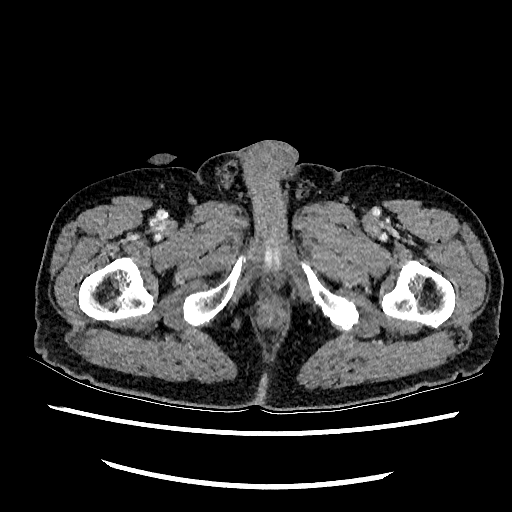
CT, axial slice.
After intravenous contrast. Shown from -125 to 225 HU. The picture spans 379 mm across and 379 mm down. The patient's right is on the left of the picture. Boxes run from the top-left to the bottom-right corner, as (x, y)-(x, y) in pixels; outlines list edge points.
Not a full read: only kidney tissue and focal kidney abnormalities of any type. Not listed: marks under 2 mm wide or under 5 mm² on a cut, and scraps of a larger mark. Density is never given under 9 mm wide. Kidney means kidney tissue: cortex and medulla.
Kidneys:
No kidney is on this slice, which lies about 24 cm below the level of the kidneys.